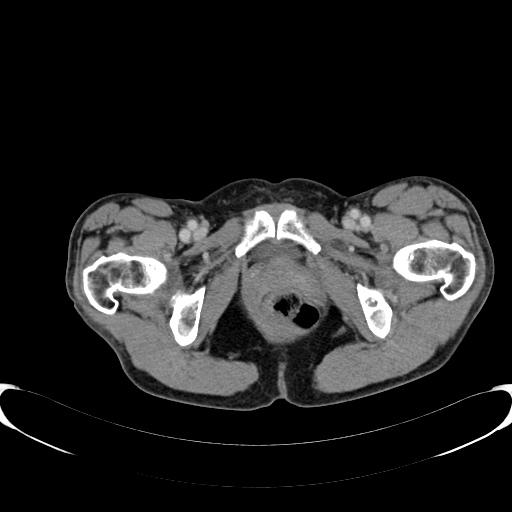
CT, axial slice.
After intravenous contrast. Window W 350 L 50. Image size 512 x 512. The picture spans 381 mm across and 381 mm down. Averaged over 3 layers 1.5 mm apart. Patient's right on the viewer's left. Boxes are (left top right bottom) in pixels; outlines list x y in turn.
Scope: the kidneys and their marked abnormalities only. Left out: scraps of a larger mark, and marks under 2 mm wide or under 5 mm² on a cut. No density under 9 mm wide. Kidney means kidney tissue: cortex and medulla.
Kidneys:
No kidney is on this slice, which lies about 16 cm below the level of the kidneys.